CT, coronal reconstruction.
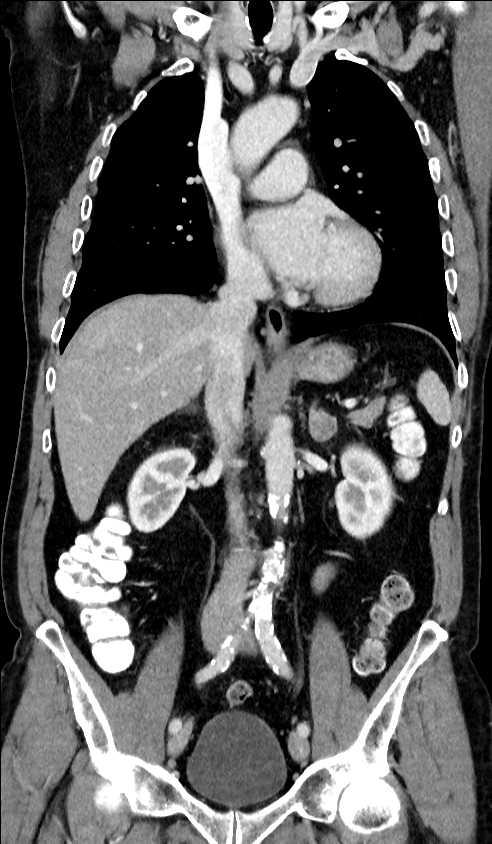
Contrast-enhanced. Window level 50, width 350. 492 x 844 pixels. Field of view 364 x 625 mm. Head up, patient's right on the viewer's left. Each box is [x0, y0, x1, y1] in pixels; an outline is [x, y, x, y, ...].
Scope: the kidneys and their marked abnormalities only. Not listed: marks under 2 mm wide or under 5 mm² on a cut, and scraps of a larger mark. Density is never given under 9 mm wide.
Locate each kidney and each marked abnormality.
Right kidney tissue: outline [166, 450, 189, 450, 195, 458, 195, 464, 190, 473, 189, 481, 185, 488, 185, 496, 182, 500, 180, 507, 178, 508, 172, 518, 161, 529, 153, 533, 143, 533, 138, 531, 132, 523, 130, 507, 128, 503, 128, 490, 135, 473, 143, 462, 156, 453]. Left kidney tissue: outline [350, 447, 364, 448, 376, 455, 384, 465, 393, 488, 392, 503, 383, 524, 376, 532, 365, 539, 358, 539, 352, 536, 343, 528, 339, 520, 338, 509, 335, 503, 336, 487, 344, 479, 344, 475, 341, 466, 341, 455, 346, 449].